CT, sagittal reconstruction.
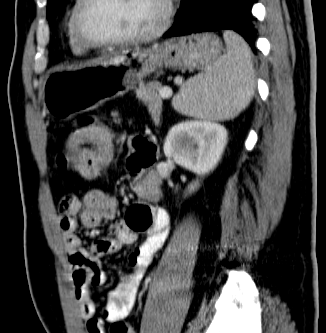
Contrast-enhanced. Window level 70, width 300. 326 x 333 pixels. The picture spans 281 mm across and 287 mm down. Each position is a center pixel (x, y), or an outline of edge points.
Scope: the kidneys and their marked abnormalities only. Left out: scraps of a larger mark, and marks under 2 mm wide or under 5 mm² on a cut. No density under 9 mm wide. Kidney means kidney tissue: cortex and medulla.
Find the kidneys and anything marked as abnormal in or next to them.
Left kidney tissue: outline (185, 120) (222, 124) (227, 131) (227, 141) (220, 161) (216, 167) (205, 176) (198, 176) (185, 169) (180, 164) (177, 164) (170, 159) (166, 158) (164, 154) (166, 136) (175, 124).
[{"finding": "abnormality", "kidney": "left", "size": "0.7 x 0.5 cm", "location": "center (196, 146)"}]